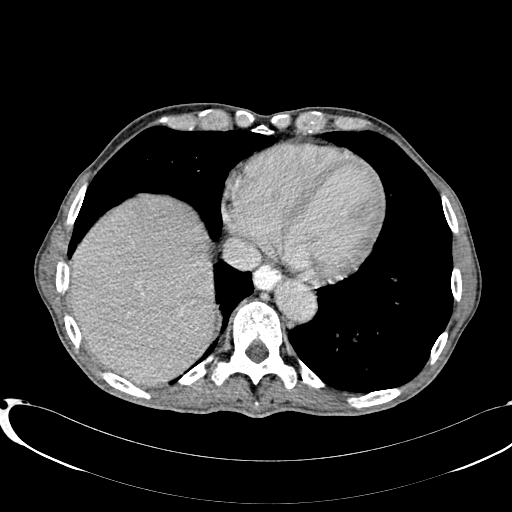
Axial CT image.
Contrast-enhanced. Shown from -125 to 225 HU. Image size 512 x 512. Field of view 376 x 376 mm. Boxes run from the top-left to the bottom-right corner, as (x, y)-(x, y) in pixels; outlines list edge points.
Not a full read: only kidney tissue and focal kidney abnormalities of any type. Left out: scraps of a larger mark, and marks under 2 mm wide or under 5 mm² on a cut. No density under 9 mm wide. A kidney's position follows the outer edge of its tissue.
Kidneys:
The slice lies above the level of the kidneys, by roughly 5 cm; no kidney tissue is cut.